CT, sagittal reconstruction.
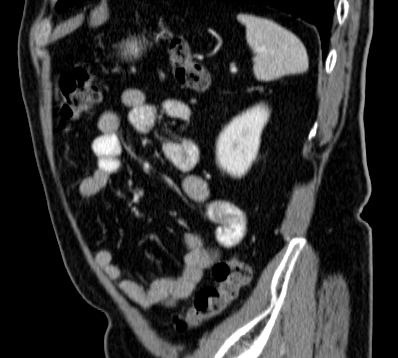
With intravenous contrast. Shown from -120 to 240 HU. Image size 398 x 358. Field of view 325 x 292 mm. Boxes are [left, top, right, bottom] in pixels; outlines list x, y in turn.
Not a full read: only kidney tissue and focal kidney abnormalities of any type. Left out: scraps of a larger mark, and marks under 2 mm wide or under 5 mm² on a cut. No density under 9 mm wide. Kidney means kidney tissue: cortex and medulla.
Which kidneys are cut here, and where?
Left kidney [215, 104, 271, 178].
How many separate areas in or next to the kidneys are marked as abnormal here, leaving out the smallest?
None.
The left kidney shows no marked abnormality here.